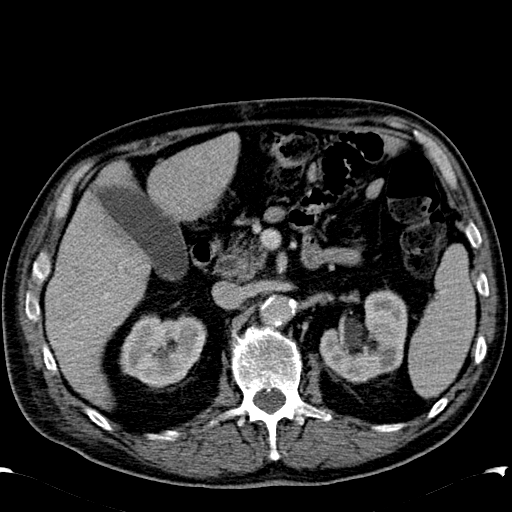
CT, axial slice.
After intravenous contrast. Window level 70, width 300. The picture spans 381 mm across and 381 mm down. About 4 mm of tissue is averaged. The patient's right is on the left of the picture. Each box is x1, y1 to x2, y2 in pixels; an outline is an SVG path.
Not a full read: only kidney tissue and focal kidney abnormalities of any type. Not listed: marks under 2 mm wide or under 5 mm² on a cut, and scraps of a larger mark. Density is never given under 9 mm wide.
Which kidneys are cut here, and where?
Right kidney tissue: x1=118 y1=314 x2=208 y2=390, at the level of its upper pole. Left kidney x1=318 y1=289 x2=409 y2=385.
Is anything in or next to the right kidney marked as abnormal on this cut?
No. No focal abnormality is marked in the right kidney on this image.
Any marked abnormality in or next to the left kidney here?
None to list on this cut.